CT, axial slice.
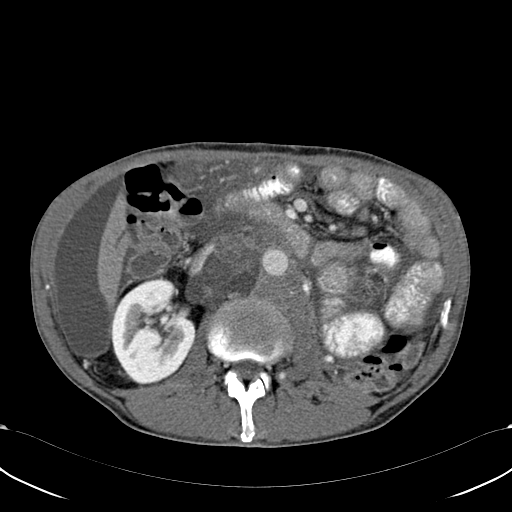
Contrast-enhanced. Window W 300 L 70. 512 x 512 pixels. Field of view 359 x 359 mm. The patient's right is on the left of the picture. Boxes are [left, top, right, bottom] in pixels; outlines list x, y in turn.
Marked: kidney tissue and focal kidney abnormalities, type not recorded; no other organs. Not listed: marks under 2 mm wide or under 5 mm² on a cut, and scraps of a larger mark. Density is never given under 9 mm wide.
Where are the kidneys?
Right kidney tissue: [110, 278, 197, 386], at the level of its interpolar region. The left renal fossa holds no kidney.
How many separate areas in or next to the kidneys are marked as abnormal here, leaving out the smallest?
None.
No lesion is recorded in the right kidney on this cut.